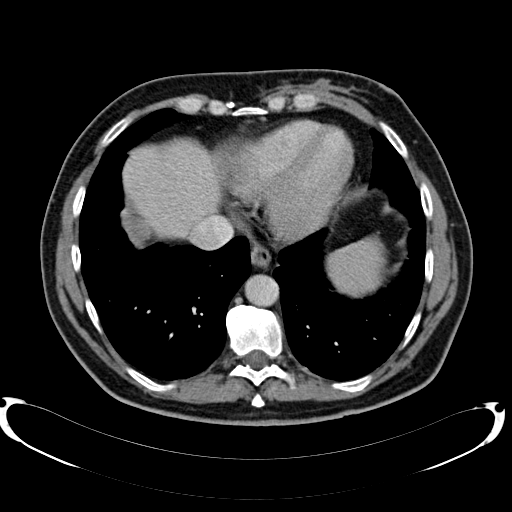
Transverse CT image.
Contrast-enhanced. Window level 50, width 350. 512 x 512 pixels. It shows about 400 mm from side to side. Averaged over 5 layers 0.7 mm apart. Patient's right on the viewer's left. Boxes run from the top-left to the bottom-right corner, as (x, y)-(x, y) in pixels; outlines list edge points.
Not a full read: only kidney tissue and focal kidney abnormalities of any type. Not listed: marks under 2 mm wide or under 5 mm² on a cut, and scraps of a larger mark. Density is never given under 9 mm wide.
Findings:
The slice lies above the level of the kidneys, by roughly 4 cm; no kidney tissue is cut.